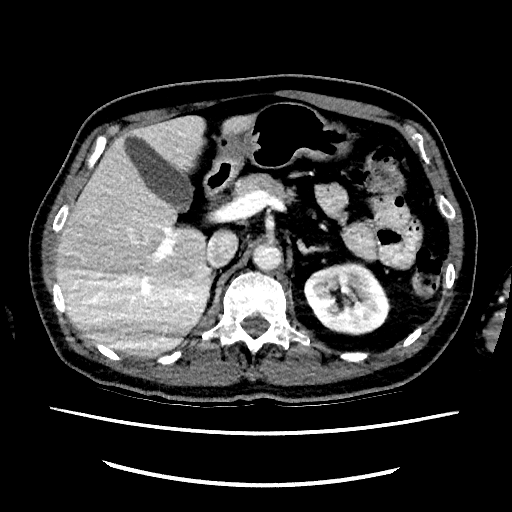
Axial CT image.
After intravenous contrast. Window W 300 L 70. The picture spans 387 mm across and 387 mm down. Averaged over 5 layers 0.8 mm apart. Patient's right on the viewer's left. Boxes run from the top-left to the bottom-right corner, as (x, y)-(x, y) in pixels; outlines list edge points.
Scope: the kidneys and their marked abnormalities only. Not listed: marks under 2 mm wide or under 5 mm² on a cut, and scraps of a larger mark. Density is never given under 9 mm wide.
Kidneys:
The right kidney is absent. Left kidney tissue: (303, 262)-(390, 336).
No focal abnormality is marked in the left kidney on this image.